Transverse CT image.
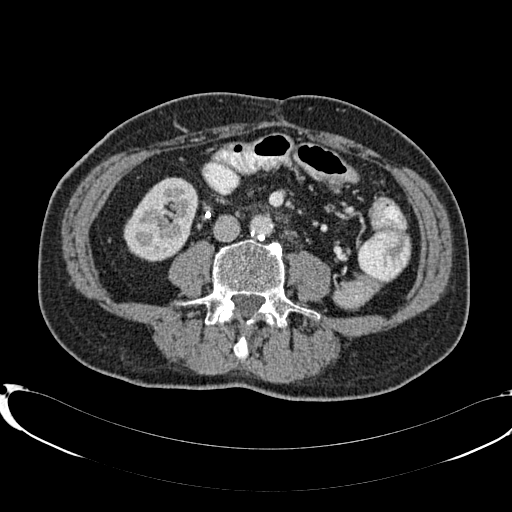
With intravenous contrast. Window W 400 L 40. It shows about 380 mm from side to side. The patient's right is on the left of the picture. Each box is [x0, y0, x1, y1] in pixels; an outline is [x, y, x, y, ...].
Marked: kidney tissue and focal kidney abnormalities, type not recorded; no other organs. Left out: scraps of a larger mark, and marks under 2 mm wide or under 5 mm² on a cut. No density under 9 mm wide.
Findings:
The right renal parenchyma is at [123, 176, 199, 262], cut through its lower pole. The left renal fossa holds no kidney.
The right kidney shows no marked lesion here.